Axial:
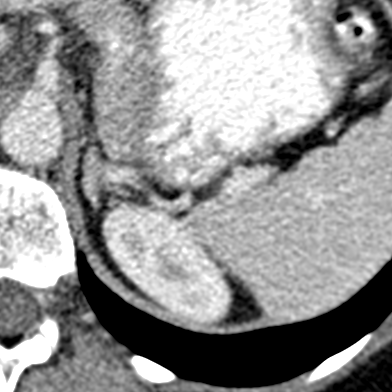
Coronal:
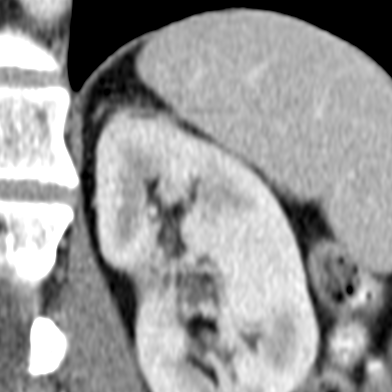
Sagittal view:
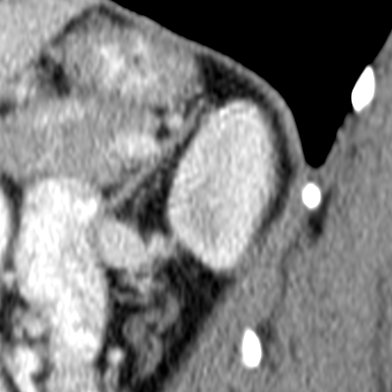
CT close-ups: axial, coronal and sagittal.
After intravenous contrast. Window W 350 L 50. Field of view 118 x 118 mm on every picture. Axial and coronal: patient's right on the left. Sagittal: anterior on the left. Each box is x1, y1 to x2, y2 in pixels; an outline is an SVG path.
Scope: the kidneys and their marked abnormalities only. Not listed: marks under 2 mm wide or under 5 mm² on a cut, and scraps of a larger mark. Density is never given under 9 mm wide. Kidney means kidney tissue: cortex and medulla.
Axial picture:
Left kidney tissue: outline M119 204H138L161 211L177 220L184 227L198 251L212 265L218 268L221 278L232 292V303L222 316L215 320H191L177 316L155 304L143 295L130 279L118 272L107 252V244L104 239V219L107 213Z, at the level of its upper pole.
No focal abnormality is marked in the left kidney on this image.
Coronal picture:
Left kidney tissue: outline M123 114L140 115L161 121L184 132L196 135L242 160L256 172L282 210L293 232L298 251L304 263L307 291L318 328L315 360L294 391H152L138 356L136 326L137 312L140 304L139 289L132 277L117 269L105 259L95 222V164L98 140L108 122Z (partly outside the picture).
No focal abnormality is marked in the left kidney on this image.
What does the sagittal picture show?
Left kidney tissue: outline M236 99L250 100L257 103L270 119L275 172L265 221L257 226L253 240L241 259L231 268L217 272L199 262L192 251L177 239L168 222L170 190L177 166L204 122L229 101Z.
The left kidney shows no marked focal abnormality here.